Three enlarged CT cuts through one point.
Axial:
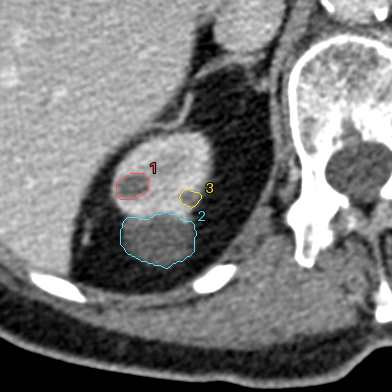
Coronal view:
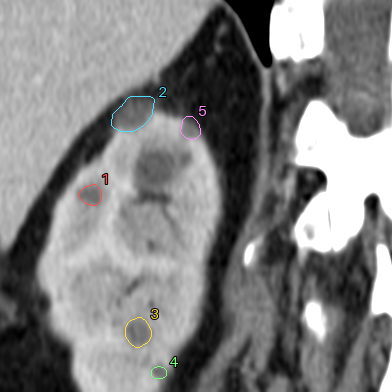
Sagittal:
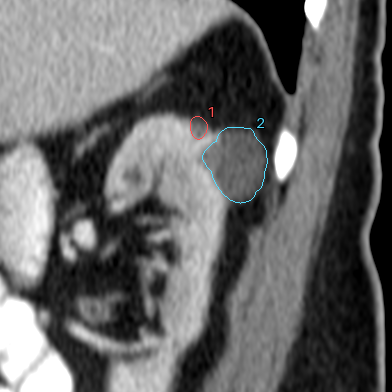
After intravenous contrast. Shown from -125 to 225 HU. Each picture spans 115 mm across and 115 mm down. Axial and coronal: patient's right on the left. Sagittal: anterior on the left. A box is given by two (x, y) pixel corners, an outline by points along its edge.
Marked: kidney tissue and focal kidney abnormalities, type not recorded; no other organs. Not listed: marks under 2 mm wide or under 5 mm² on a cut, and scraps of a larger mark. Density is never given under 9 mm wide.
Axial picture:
The right renal parenchyma is at (107, 132)-(217, 227), cut through its upper pole.
1. 10 by 7 mm focal lesion of the right kidney, lateral part.
2. Focal lesion of the right kidney, posterior part, 22 by 16 mm, about 15 HU inside, near water density, hypodense to the adjacent parenchyma (120 HU).
3. The right kidney has a focal lesion of 6 by 5 mm.
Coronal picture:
Right kidney tissue: outline (154, 106) (158, 106) (165, 112) (181, 114) (184, 120) (183, 131) (186, 135) (193, 137) (201, 132) (203, 134) (216, 173) (219, 190) (219, 209) (205, 267) (205, 294) (198, 310) (193, 331) (171, 367) (169, 369) (159, 368) (154, 371) (153, 374) (164, 380) (162, 391) (83, 391) (75, 374) (71, 346) (57, 334) (54, 327) (44, 283) (43, 265) (52, 222) (58, 204) (77, 175) (102, 152) (110, 141) (114, 130) (136, 128) (149, 117).
1. Focal lesion of the right kidney, lateral part, 6 by 5 mm.
2. Focal lesion of the right kidney, upper pole, 14 by 9 mm.
3. 8 by 7 mm focal lesion of the right kidney.
4. Focal lesion of the right kidney, under 5 mm on this cut.
5. The right kidney has a focal lesion of 6 by 5 mm, medial upper pole.
Marked but not outlined on the picture:
Focal lesion of the right kidney, at (134, 148)-(189, 195); seen only at its margin on this cut.
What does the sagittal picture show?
Right kidney tissue: outline (155, 113) (186, 117) (192, 124) (193, 131) (197, 137) (201, 136) (207, 128) (219, 130) (218, 142) (207, 152) (205, 157) (214, 172) (219, 186) (232, 203) (226, 208) (221, 228) (202, 326) (199, 335) (183, 352) (173, 369) (170, 391) (110, 391) (110, 365) (130, 361) (139, 354) (139, 348) (142, 343) (152, 342) (164, 334) (166, 317) (164, 302) (169, 294) (175, 273) (175, 253) (170, 212) (157, 194) (153, 190) (141, 188) (129, 194) (109, 194) (107, 192) (110, 169) (125, 140) (137, 130) (139, 123) (146, 122).
1. Focal lesion of the right kidney, posterior upper pole, 6 by 4 mm.
2. The right kidney has a focal lesion of 22 by 18 mm, posterior upper pole.
Marked but not outlined on the picture:
Right renal focal lesion, at (126, 167)-(142, 186); seen only at its margin on this cut.
Axial (179, 189)-(202, 209), coronal (180, 116)-(201, 140) and sagittal (190, 116)-(208, 140) show the same focal lesion: right kidney, upper pole, transverse 6 mm, AP 5 mm, craniocaudal 6 mm.